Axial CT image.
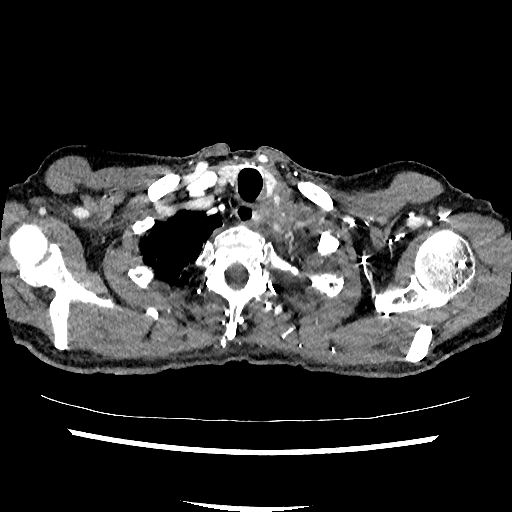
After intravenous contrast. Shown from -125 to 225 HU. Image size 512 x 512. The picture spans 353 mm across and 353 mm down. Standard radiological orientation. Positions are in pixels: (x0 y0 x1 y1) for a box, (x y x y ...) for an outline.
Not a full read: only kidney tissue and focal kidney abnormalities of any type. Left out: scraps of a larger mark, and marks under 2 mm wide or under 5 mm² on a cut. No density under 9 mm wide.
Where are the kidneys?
This slice is roughly 23 cm above the level of the kidneys and shows no kidney.
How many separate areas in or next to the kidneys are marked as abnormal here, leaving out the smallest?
None.